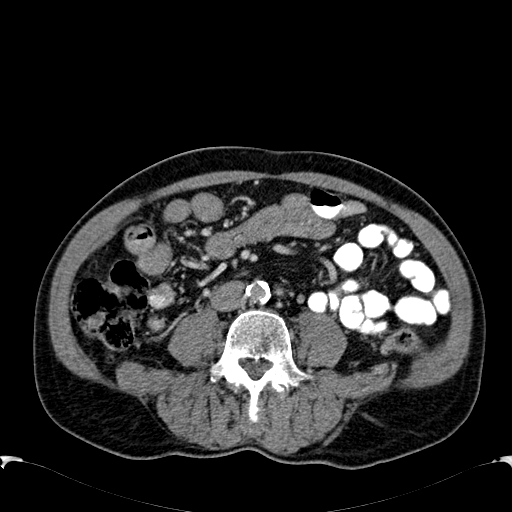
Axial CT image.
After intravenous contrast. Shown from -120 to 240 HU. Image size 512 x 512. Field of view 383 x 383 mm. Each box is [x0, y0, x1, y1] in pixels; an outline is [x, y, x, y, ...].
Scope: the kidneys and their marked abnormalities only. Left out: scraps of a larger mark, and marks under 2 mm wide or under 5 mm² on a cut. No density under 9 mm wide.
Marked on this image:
This slice is less than 3 cm below the level of the kidneys and shows no kidney.